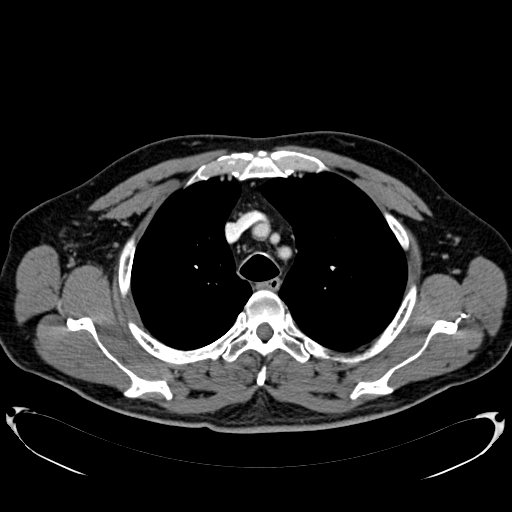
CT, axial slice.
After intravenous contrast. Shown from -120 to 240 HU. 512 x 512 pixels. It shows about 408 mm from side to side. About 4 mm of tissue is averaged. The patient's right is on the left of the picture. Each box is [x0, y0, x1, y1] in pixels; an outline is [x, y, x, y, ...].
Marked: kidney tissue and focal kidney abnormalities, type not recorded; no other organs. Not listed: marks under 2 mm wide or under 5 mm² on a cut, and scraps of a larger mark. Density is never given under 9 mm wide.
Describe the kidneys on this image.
No kidney is on this slice, which lies roughly 25 cm above the level of the kidneys.